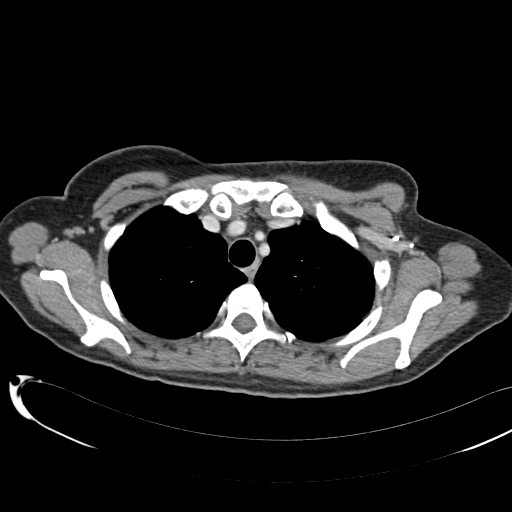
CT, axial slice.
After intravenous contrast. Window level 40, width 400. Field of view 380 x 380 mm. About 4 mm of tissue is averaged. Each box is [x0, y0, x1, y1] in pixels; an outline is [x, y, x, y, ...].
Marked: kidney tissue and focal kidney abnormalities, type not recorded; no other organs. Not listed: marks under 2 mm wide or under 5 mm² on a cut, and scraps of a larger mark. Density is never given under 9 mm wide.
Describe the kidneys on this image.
The slice lies above the level of the kidneys, by about 21 cm; no kidney tissue is cut.